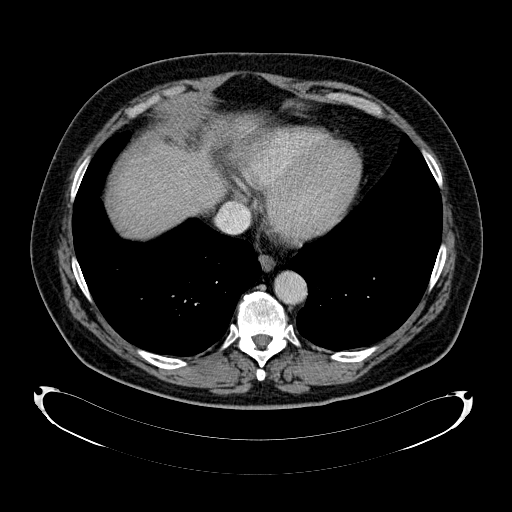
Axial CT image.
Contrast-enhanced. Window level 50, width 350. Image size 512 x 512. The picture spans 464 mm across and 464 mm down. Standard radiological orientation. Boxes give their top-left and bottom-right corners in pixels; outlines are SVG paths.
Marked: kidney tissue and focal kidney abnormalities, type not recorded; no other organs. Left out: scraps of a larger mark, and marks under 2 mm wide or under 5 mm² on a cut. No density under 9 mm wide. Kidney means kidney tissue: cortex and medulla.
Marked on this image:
No kidney is on this slice, which lies roughly 7 cm above the level of the kidneys.